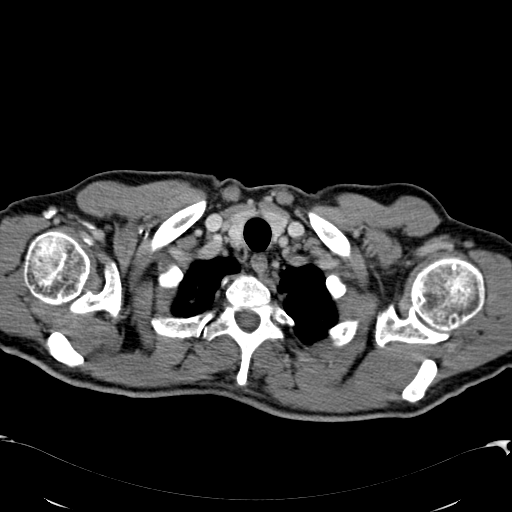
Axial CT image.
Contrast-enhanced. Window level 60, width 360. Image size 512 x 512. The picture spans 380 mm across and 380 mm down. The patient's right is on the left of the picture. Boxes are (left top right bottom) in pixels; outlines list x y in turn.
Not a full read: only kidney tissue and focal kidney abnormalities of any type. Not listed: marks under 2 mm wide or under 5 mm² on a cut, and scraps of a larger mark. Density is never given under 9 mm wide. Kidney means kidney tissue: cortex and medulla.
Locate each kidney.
This slice is about 25 cm above the level of the kidneys and shows no kidney.
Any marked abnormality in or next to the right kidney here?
No.
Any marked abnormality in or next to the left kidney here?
No.